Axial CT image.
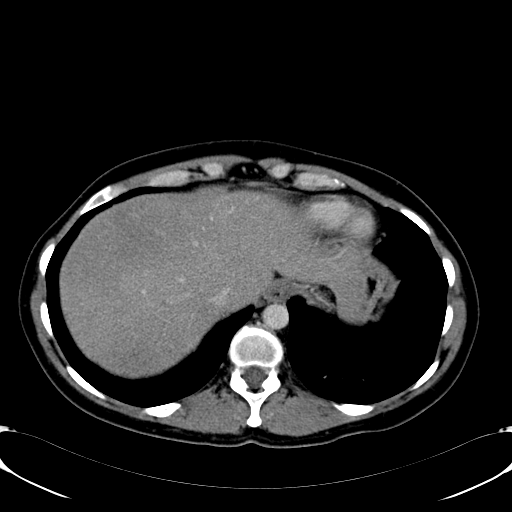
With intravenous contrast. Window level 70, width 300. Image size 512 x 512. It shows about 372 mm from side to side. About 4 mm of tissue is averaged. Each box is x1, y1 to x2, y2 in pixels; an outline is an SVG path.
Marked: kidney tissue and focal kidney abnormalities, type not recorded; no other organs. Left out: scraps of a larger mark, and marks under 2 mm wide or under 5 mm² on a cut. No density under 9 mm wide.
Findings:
This slice is less than 3 cm above the level of the kidneys and shows no kidney.